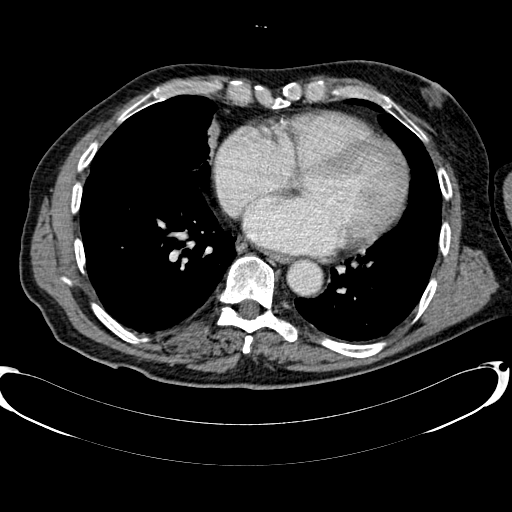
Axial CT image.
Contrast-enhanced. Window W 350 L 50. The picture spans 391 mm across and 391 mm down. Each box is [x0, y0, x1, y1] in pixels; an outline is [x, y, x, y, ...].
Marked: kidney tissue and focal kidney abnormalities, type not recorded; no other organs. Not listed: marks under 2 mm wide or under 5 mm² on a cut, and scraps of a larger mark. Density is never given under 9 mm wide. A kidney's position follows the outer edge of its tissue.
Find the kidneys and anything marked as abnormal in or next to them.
This slice is roughly 10 cm above the level of the kidneys and shows no kidney.